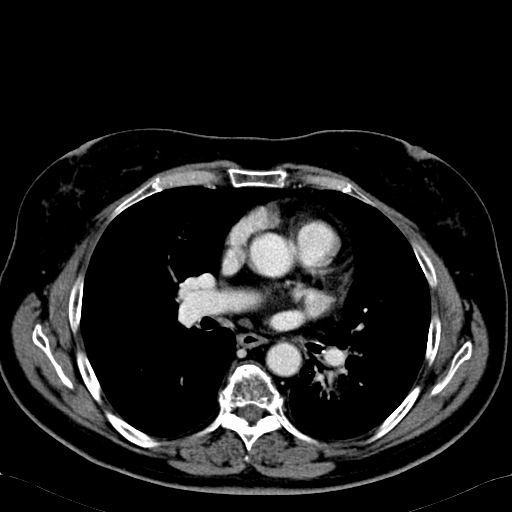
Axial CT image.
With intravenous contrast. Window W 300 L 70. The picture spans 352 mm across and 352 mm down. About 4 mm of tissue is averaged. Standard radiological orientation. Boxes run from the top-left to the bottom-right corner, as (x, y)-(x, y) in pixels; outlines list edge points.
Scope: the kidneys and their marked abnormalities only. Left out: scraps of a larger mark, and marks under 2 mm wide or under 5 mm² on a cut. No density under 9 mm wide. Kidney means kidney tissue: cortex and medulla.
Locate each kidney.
This slice is about 14 cm above the level of the kidney and shows no kidney.
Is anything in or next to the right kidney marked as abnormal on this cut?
No.
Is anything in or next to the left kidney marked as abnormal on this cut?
No.